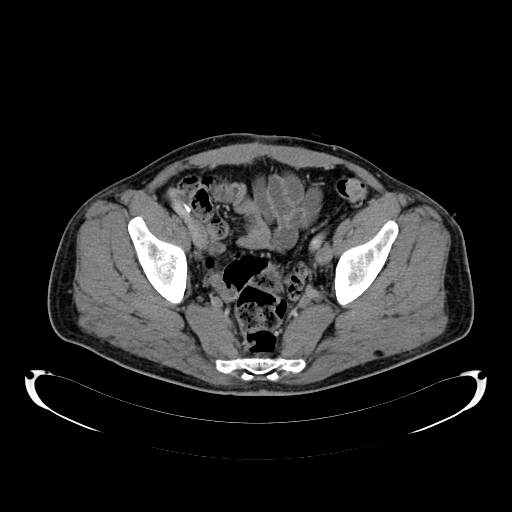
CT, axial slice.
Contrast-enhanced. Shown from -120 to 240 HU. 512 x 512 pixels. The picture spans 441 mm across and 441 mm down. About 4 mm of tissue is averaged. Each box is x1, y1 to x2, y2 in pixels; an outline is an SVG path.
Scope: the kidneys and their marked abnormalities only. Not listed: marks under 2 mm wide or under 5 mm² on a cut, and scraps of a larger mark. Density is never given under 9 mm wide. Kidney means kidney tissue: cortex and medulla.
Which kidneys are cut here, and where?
This slice is about 11 cm below the level of the kidneys and shows no kidney.
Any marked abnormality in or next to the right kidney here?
No.
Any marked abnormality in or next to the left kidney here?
No.